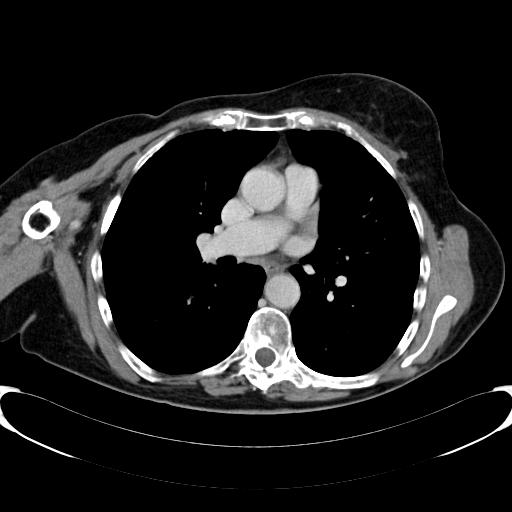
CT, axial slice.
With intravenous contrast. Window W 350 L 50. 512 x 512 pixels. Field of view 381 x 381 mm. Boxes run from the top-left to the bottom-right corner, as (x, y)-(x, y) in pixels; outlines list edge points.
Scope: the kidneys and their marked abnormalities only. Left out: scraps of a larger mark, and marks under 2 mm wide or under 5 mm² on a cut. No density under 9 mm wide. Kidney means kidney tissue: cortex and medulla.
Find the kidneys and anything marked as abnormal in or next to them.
This slice is about 9 cm above the level of the kidneys and shows no kidney.